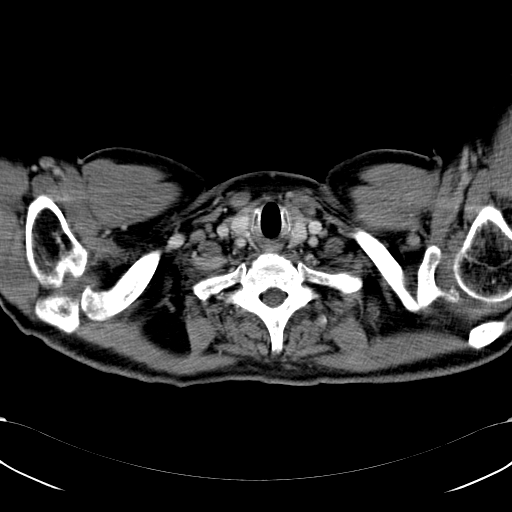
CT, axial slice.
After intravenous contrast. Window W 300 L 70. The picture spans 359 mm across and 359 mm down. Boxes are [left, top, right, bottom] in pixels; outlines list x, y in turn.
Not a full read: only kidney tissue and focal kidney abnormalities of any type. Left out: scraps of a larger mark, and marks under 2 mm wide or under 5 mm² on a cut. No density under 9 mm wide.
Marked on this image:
No kidney is on this slice, which lies about 29 cm above the level of the kidneys.